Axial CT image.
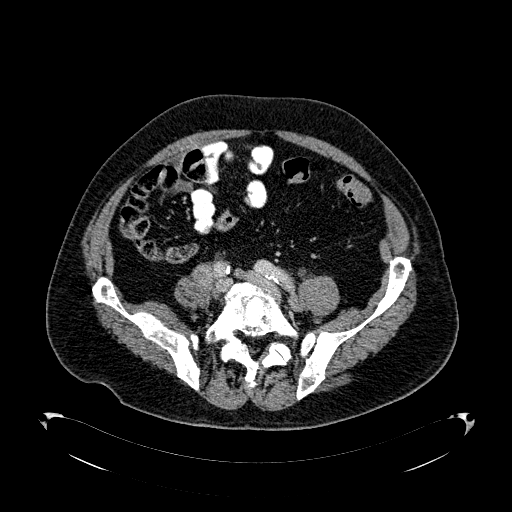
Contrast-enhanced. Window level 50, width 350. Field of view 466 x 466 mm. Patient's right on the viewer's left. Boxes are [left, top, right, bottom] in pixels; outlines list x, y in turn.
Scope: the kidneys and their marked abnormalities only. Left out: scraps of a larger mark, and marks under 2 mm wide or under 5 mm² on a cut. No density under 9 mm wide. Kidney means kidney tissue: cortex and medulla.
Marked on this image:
The slice lies below the level of the kidneys, by roughly 9 cm; no kidney tissue is cut.